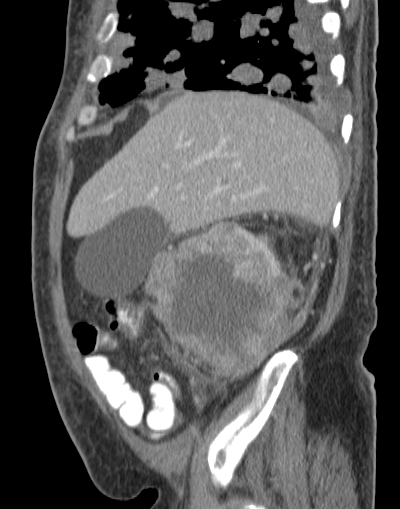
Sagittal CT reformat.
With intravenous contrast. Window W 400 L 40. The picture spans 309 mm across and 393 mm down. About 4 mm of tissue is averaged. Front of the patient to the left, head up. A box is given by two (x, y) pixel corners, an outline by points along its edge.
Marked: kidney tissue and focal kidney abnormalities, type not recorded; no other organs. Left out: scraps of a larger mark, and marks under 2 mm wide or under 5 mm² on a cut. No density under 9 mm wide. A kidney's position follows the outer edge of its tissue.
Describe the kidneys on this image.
Right kidney tissue: outline (246, 230) (258, 237) (266, 237) (268, 239) (268, 242) (270, 246) (269, 251) (259, 249) (255, 243) (255, 238) (251, 237) (246, 233).
- 128 x 118 mm focal lesion of the right kidney, outline (225, 221) (238, 223) (252, 237) (254, 237) (255, 242) (258, 246) (261, 249) (267, 250) (268, 255) (274, 261) (276, 261) (278, 268) (276, 269) (279, 272) (282, 272) (286, 276) (300, 277) (301, 284) (306, 288) (305, 292) (301, 293) (306, 294) (306, 301) (302, 302) (296, 311) (291, 313) (290, 314) (308, 314) (306, 318) (306, 324) (300, 330) (297, 331) (292, 336) (292, 338) (277, 346) (273, 350) (273, 353) (270, 354) (266, 359) (260, 361) (257, 364) (259, 368) (253, 370) (252, 373) (249, 375) (233, 379) (228, 379) (226, 377) (210, 373) (210, 369) (208, 366) (179, 365) (165, 356) (168, 353) (168, 348) (172, 344) (170, 342) (170, 338) (162, 329) (160, 323) (161, 318) (156, 315) (152, 309) (156, 306) (158, 300) (151, 295) (146, 289) (148, 273) (152, 269) (151, 265) (156, 258) (157, 253) (176, 251) (179, 248) (177, 245) (185, 239) (189, 239) (194, 235) (206, 233) (214, 224); attenuation near 40 HU, close to the kidney tissue beside it (about 50 HU).